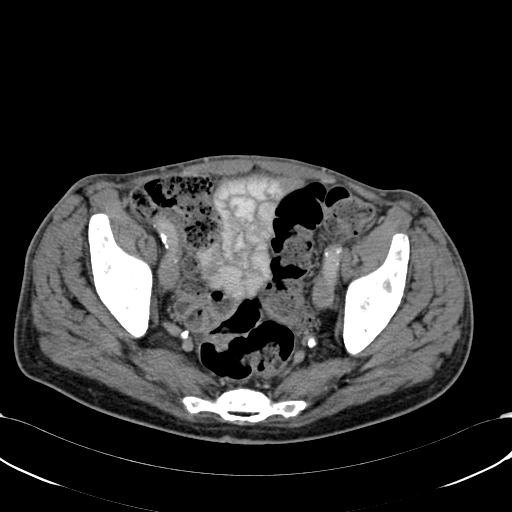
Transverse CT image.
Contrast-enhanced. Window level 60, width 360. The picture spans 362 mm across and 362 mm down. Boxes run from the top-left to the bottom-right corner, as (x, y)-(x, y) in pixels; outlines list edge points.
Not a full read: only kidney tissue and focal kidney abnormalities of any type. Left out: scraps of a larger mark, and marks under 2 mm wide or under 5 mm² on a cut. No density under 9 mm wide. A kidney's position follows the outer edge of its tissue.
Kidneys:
This slice is roughly 11 cm below the level of the kidneys and shows no kidney.